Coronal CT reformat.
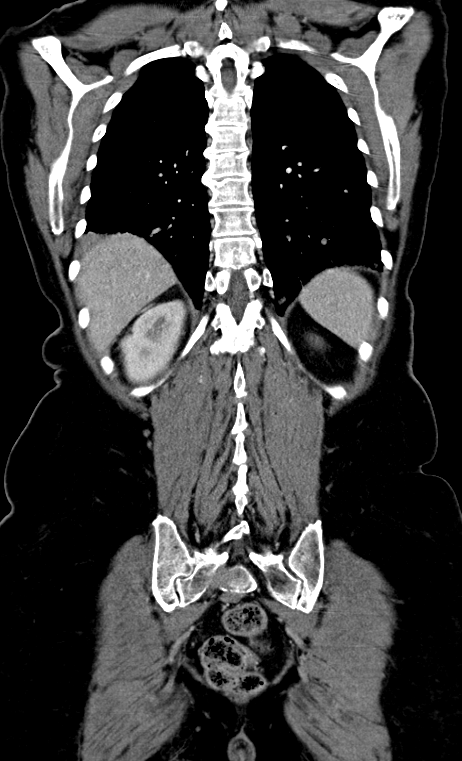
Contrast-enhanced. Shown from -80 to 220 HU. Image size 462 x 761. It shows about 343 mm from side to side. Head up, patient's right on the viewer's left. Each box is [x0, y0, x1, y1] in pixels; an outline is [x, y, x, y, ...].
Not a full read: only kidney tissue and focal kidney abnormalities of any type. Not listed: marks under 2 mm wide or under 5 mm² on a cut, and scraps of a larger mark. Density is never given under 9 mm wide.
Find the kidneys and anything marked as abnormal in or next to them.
Right kidney tissue: outline [173, 301, 182, 302, 186, 308, 186, 316, 182, 327, 182, 334, 178, 347, 168, 363, 155, 379, 146, 383, 131, 380, 128, 376, 125, 364, 122, 342, 132, 333, 131, 329, 133, 325, 145, 311, 152, 306]. No left kidney on this image.
0.5 x 0.4 cm focal lesion of the right kidney, lateral part, at [124, 329, 133, 336].